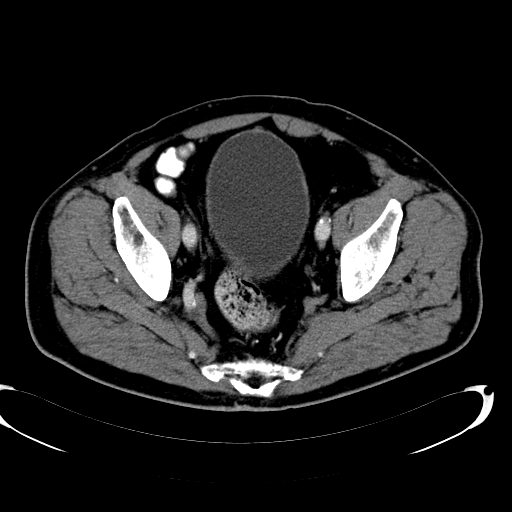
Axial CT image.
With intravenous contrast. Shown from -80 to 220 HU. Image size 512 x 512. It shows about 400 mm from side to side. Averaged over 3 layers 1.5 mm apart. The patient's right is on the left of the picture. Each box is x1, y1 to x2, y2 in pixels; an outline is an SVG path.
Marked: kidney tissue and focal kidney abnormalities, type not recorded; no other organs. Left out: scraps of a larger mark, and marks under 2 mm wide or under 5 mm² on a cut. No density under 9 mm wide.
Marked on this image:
The slice lies below the level of the kidney, by roughly 12 cm; no kidney tissue is cut.